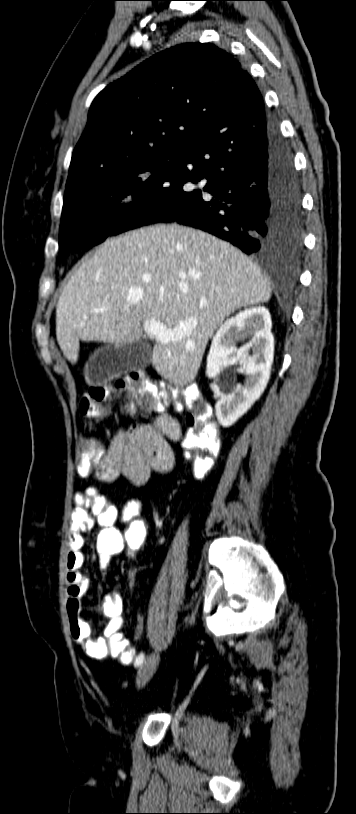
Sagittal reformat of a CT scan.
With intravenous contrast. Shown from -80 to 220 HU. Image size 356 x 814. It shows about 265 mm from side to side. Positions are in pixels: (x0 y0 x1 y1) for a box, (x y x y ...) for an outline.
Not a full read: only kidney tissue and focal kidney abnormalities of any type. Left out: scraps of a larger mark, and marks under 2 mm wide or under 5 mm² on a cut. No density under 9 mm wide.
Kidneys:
The right renal parenchyma is at (204 304 276 429).
The right kidney shows no marked focal abnormality here.